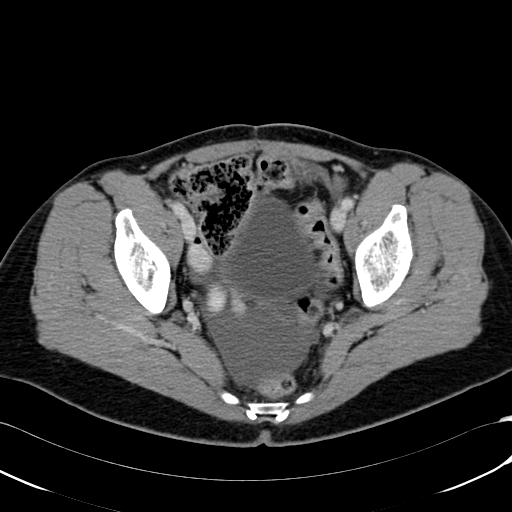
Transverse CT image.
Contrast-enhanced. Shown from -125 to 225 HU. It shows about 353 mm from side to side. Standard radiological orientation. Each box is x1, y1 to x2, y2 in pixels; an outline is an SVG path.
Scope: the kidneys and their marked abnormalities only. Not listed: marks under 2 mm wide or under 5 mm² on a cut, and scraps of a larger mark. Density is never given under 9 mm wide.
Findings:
No kidney is on this slice, which lies about 13 cm below the level of the kidneys.